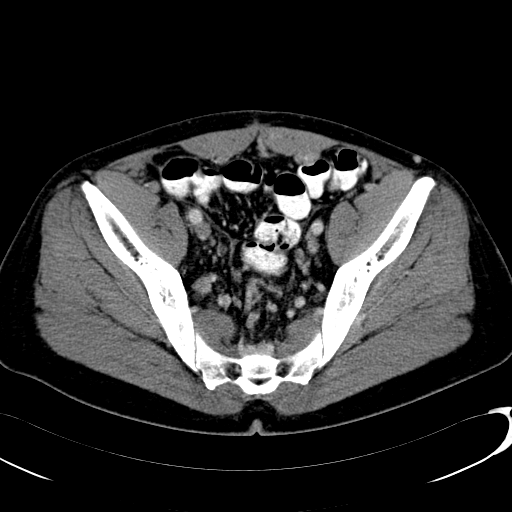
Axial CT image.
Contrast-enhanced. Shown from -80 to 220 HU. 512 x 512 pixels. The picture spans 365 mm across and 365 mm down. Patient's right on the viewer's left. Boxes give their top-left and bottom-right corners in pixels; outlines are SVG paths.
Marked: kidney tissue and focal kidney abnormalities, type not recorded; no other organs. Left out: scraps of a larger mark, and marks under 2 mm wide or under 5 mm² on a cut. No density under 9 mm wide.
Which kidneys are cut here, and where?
This slice is about 13 cm below the level of the kidneys and shows no kidney.
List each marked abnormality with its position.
None.